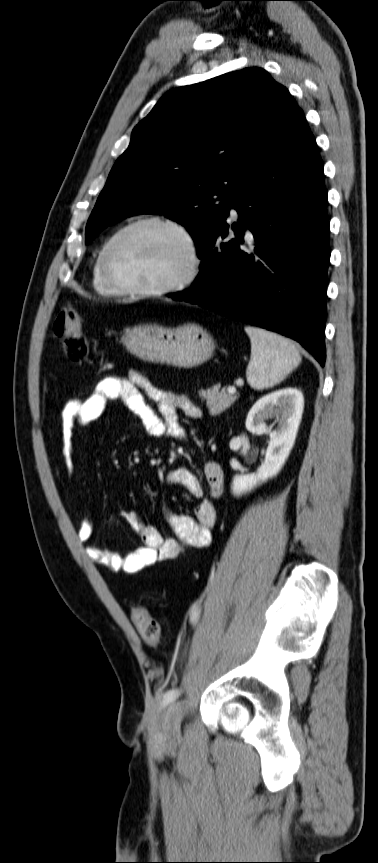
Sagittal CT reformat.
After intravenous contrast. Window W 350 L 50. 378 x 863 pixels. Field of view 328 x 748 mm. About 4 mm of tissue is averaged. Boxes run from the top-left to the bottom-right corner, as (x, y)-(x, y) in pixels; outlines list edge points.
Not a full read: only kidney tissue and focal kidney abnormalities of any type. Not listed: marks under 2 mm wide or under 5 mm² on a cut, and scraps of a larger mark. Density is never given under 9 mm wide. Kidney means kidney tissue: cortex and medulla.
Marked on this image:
Left kidney tissue: outline (287, 387) (294, 387) (302, 391) (304, 397) (304, 408) (302, 417) (292, 450) (281, 470) (275, 477) (267, 481) (257, 483) (256, 486) (247, 493) (236, 495) (231, 487) (235, 475) (254, 473) (265, 459) (267, 446) (269, 442) (269, 435) (267, 430) (265, 432) (262, 431) (261, 433) (254, 433) (246, 427) (245, 419) (249, 414) (249, 410) (264, 395).
The left kidney shows no marked focal abnormality here.